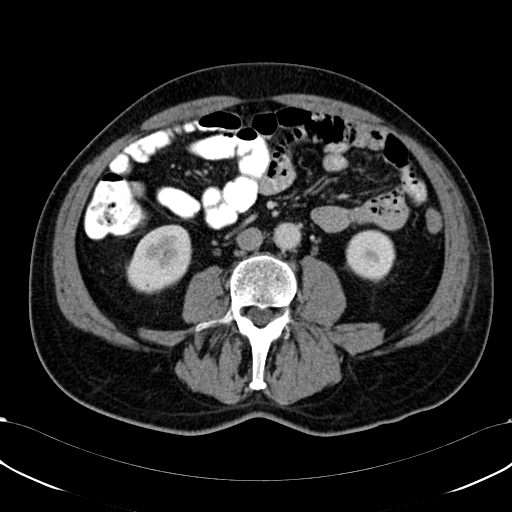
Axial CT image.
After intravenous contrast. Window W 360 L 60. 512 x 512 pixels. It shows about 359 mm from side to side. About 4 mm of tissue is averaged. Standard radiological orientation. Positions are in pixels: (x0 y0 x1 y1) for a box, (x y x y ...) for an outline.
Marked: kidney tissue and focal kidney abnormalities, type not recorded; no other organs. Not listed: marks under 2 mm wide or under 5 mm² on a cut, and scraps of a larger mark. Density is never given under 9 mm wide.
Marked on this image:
The right renal parenchyma is at (126 223 193 294), cut through its lower pole. Left kidney tissue: (345 229 397 283), at the level of its lower pole.
No focal abnormality is marked in the left kidney on this image.